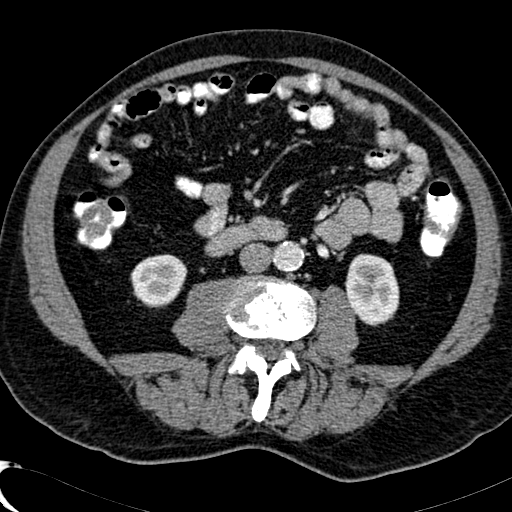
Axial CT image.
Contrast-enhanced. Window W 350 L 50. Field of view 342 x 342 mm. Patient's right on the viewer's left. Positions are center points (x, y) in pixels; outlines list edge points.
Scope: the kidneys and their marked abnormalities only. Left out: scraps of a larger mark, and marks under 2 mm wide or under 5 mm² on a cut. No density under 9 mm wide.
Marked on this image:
Right kidney tissue: outline (163, 255) (175, 256) (178, 259) (180, 259) (186, 266) (186, 278) (184, 279) (183, 286) (181, 287) (180, 292) (175, 297) (174, 301) (164, 305) (163, 307) (150, 307) (149, 305) (144, 304) (135, 295) (135, 290) (133, 289) (132, 283) (132, 272) (133, 269) (142, 260) (147, 259) (148, 257); the slice crosses its lower pole. Left kidney tissue: outline (362, 254) (370, 254) (373, 256) (382, 257) (384, 260) (386, 260) (394, 269) (394, 274) (397, 278) (398, 289) (400, 290) (400, 301) (398, 302) (398, 308) (394, 316) (388, 322) (380, 323) (379, 325) (370, 325) (369, 323) (364, 322) (355, 313) (352, 306) (350, 305) (349, 299) (347, 298) (346, 278) (347, 272) (349, 271) (350, 263) (356, 256), at the level of its lower pole.
No focal abnormality is marked in either kidney on this image.